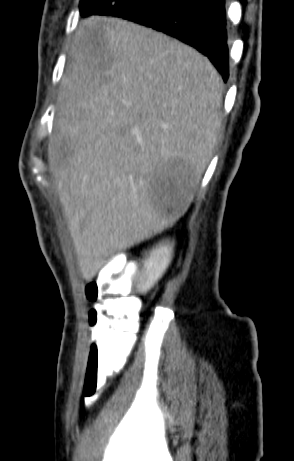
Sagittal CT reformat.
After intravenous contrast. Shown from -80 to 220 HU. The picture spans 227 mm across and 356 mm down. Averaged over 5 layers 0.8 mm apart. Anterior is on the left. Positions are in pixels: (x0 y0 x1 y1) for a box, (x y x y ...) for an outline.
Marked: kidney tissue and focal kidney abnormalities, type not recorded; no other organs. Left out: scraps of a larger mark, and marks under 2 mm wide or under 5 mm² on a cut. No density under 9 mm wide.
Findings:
Right kidney tissue: (134 244 174 295).
The right kidney shows no marked focal lesion here.